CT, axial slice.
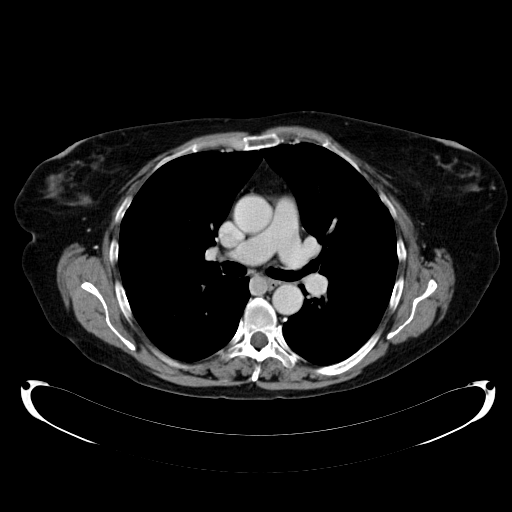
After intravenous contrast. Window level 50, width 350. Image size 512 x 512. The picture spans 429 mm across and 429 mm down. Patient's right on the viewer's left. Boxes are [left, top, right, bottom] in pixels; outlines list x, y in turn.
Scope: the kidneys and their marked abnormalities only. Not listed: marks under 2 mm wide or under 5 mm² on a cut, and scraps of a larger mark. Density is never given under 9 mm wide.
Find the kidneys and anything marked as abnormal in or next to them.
No kidney is on this slice, which lies about 14 cm above the level of the kidney.